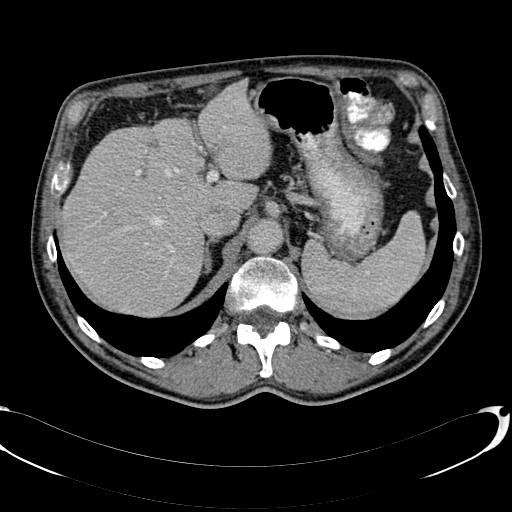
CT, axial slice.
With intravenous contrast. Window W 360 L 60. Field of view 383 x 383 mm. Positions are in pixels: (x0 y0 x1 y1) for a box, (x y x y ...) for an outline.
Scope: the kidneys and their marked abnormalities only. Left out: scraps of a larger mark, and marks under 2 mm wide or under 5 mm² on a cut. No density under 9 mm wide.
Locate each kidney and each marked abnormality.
This slice is less than 3 cm above the level of the kidneys and shows no kidney.